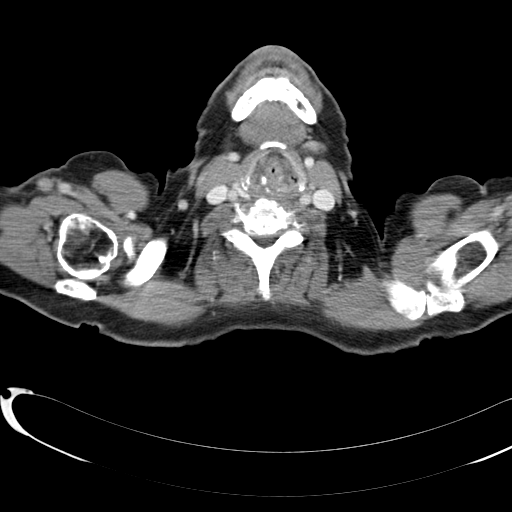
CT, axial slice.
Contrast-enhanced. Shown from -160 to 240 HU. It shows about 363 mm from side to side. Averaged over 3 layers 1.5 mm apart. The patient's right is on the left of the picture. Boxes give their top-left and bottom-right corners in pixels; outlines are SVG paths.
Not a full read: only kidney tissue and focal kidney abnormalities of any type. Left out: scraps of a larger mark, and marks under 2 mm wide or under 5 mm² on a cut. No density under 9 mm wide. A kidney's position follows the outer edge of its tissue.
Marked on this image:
The slice lies above the level of the kidneys, by roughly 28 cm; no kidney tissue is cut.